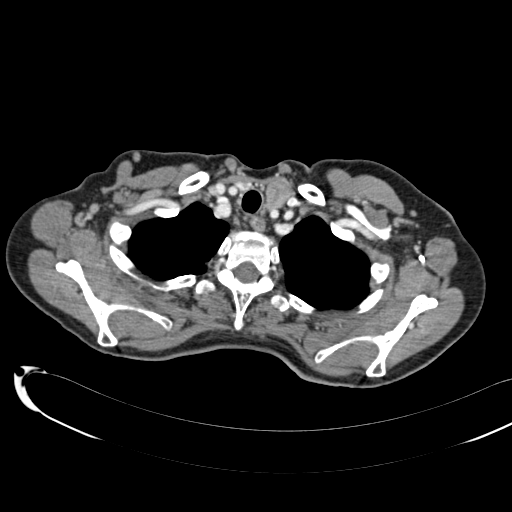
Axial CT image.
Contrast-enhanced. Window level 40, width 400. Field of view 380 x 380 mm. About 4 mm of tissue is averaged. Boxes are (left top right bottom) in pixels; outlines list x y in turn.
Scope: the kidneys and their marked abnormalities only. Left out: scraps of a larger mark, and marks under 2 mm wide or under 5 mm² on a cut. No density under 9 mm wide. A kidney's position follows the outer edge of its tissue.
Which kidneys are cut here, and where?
The slice lies above the level of the kidneys, by roughly 22 cm; no kidney tissue is cut.
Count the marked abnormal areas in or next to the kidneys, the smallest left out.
None.